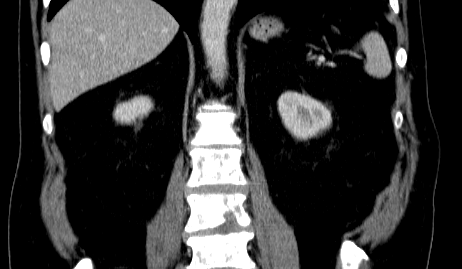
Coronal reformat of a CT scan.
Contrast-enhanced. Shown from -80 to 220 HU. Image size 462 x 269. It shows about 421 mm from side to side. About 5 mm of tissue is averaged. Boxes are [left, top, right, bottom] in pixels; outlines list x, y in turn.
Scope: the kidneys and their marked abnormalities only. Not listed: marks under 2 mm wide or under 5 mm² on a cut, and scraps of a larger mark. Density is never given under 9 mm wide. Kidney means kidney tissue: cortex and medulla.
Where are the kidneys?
The right renal parenchyma is at [110, 93, 156, 126]. Left kidney tissue: [275, 89, 334, 141].
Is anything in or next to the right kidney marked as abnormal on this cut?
Yes. The right kidney has a focal abnormality of 10 x 8 mm, at [132, 120, 145, 133].
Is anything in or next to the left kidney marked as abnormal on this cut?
No. No focal abnormality is recorded in the left kidney on this cut.